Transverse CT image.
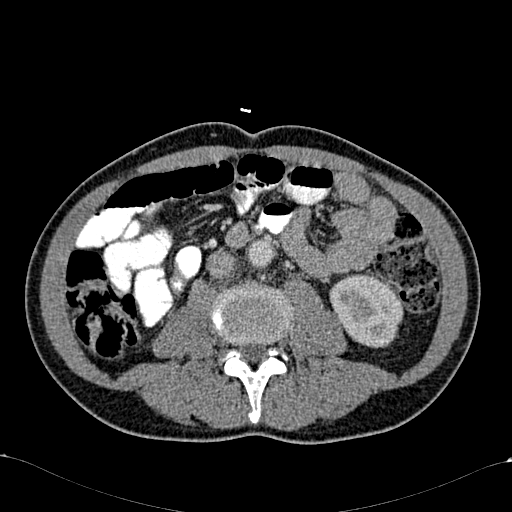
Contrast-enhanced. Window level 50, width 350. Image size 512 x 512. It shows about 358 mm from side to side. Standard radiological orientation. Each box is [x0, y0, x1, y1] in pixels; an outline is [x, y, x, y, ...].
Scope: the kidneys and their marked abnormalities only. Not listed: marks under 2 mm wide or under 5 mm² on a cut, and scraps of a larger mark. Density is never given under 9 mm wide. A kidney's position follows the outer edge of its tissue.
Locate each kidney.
The right kidney is not seen on this cut. Left kidney tissue: outline [350, 276, 368, 276, 382, 280, 386, 285, 388, 285, 392, 289, 392, 291, 396, 295, 398, 295, 400, 301, 402, 302, 403, 319, 400, 323, 398, 333, 396, 334, 396, 338, 393, 340, 393, 342, 390, 345, 386, 346, 385, 348, 370, 348, 369, 346, 363, 345, 362, 343, 356, 342, 343, 328, 342, 323, 340, 322, 335, 311, 333, 310, 332, 303, 330, 302, 330, 290, 340, 280]; the slice crosses its lower third.
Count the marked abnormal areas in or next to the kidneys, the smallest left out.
None.
No focal lesion is recorded in the left kidney on this cut.